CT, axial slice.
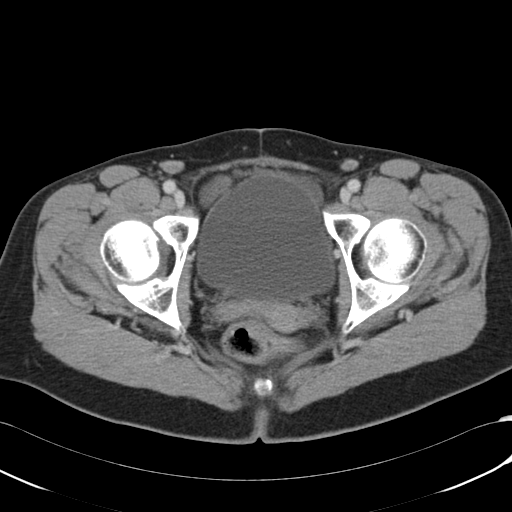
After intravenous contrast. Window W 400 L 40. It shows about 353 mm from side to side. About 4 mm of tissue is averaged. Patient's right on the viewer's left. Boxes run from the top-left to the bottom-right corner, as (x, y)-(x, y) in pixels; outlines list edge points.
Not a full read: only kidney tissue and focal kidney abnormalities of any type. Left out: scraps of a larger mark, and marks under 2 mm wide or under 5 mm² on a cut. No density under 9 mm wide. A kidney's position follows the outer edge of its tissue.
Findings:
No kidney is on this slice, which lies roughly 16 cm below the level of the kidneys.